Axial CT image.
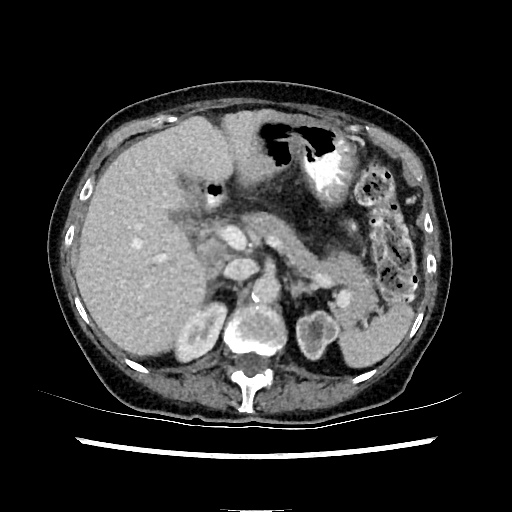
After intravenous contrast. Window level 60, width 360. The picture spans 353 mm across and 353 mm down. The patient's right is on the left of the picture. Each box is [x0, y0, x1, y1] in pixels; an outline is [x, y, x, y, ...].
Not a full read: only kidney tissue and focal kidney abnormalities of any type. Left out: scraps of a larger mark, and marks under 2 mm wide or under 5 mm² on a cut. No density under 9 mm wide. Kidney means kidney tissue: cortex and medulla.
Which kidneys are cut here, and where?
The right renal parenchyma is at [174, 301, 228, 362], at the level of its upper third. Left kidney tissue: [294, 309, 340, 363], at the level of its upper third.
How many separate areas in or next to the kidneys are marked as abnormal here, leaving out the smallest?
None.
No lesion is recorded in either kidney on this cut.